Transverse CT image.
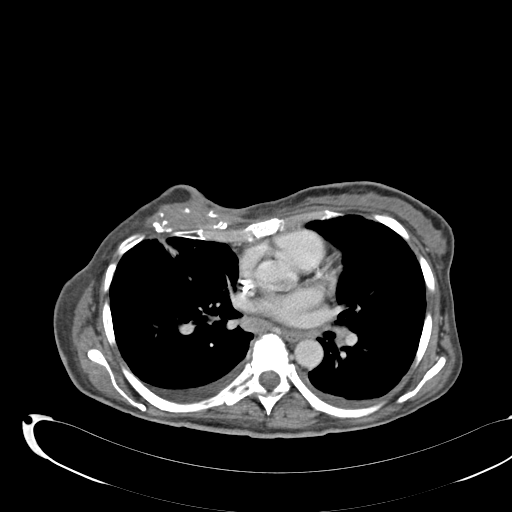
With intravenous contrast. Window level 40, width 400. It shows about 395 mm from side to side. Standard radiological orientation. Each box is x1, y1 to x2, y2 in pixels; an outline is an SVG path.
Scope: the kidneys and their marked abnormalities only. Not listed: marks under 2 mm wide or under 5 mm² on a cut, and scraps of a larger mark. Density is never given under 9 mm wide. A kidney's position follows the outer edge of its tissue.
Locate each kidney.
This slice is about 10 cm above the level of the kidneys and shows no kidney.
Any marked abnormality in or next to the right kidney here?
No.
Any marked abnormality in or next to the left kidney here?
No.